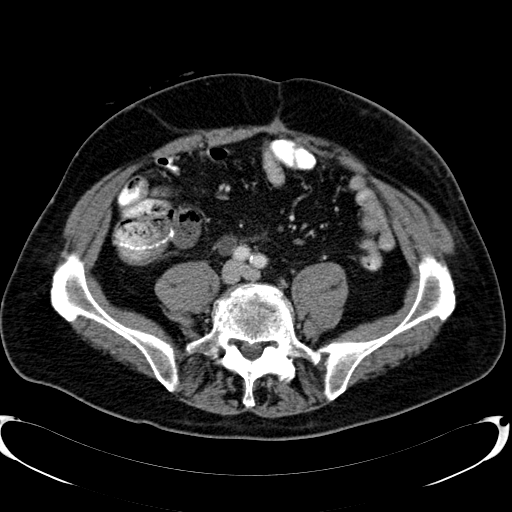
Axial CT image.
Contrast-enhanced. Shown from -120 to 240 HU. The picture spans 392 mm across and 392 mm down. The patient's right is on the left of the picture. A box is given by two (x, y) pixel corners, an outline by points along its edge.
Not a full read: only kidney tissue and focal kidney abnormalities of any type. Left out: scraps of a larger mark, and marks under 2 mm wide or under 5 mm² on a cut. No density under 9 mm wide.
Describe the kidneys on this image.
This slice is about 3 cm below the level of the kidneys and shows no kidney.